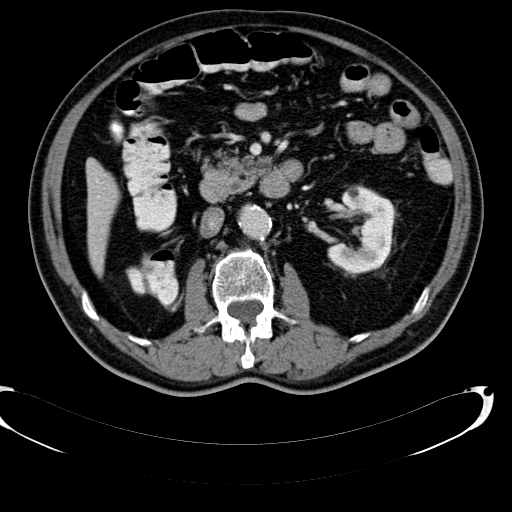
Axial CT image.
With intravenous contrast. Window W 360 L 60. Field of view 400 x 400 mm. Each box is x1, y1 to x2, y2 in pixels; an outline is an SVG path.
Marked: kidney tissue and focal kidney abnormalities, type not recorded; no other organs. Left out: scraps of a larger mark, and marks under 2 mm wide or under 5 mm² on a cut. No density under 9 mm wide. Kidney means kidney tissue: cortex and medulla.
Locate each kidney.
There is no right kidney. Left kidney tissue: outline M355 184H359L364 188L371 190L380 196L386 198L393 205L394 209L392 244L387 260L378 268L368 272L361 273L348 272L339 267L331 260L328 255L329 248L336 243H344L355 248L361 246L363 243V228L370 218V216L364 211L353 210L349 208L343 202V195L345 192L351 196L357 195L358 191L354 187Z, at the level of its interpolar region.
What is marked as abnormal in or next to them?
The left kidney has a focal abnormality of 0.9 x 0.8 cm, anterior part, at x1=346 y1=185 x2=359 y2=197.